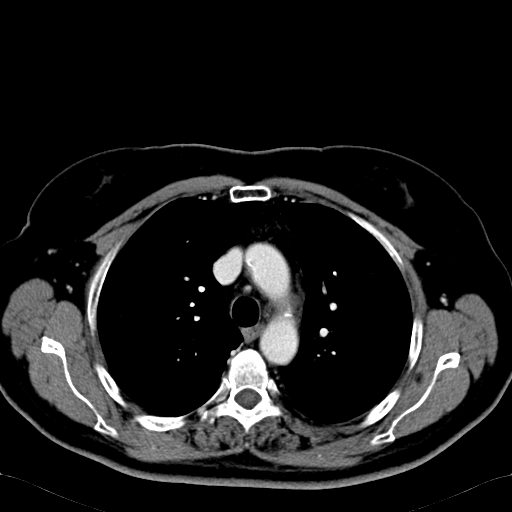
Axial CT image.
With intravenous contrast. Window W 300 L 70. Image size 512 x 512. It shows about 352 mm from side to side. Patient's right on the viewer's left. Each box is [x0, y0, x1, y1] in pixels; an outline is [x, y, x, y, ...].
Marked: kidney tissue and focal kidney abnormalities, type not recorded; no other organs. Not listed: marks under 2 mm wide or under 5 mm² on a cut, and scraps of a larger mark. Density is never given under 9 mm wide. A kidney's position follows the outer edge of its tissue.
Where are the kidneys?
This slice is about 19 cm above the level of the kidney and shows no kidney.
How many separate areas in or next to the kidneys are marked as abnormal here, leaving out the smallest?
None.